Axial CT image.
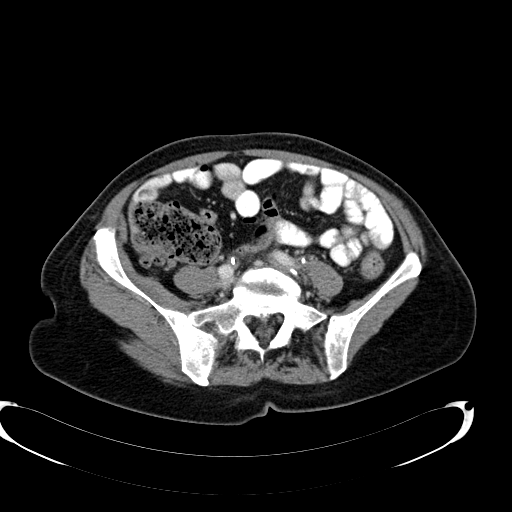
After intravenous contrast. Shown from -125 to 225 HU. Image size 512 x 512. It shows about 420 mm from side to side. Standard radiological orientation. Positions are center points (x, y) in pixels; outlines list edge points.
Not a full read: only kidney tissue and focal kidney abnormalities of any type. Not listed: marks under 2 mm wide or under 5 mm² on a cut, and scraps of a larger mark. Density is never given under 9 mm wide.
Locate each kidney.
No kidney is on this slice, which lies about 7 cm below the level of the kidneys.
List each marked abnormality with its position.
None.